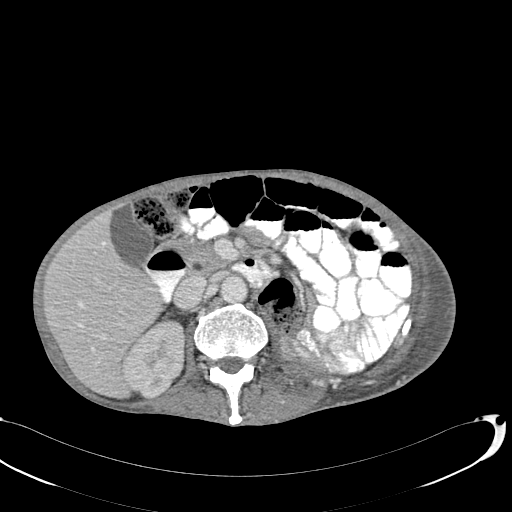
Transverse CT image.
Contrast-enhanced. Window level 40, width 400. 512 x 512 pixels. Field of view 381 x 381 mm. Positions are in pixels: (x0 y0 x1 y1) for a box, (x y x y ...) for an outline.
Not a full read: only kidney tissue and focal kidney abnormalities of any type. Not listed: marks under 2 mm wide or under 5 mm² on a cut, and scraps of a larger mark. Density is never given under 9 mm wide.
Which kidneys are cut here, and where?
Right kidney tissue: (122 321 186 400), at the level of its upper pole. The left kidney is not seen on this cut.
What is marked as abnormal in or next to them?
No abnormality is recorded in the right kidney on this cut.